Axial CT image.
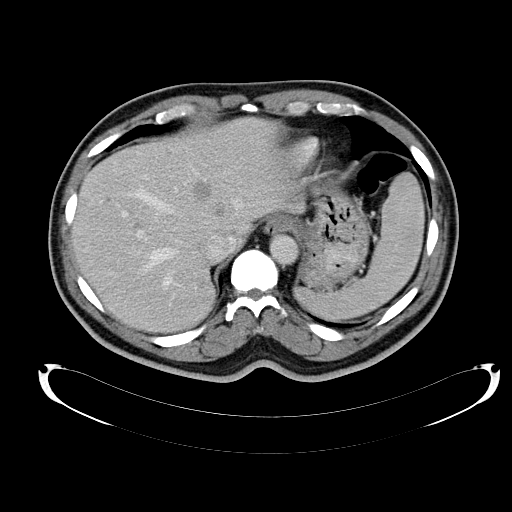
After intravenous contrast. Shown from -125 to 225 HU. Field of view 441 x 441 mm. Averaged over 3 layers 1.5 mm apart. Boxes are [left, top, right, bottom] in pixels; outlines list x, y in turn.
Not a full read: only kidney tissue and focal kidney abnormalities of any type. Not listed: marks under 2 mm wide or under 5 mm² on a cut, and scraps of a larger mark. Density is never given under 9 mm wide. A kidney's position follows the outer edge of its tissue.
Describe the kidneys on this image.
The slice lies above the level of the kidneys, by about 3 cm; no kidney tissue is cut.